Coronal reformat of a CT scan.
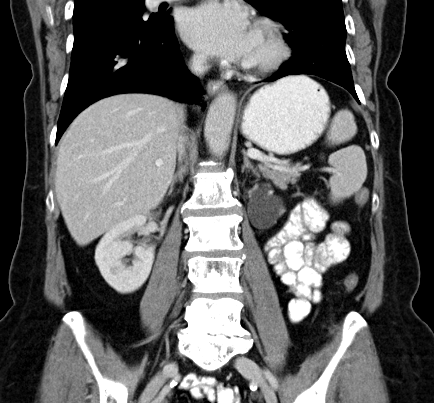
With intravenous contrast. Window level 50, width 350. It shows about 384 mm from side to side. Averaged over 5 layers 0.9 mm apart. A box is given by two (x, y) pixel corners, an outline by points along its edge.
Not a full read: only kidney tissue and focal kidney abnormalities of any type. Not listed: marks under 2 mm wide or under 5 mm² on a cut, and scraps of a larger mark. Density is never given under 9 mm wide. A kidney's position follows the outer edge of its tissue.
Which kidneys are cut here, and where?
The right renal parenchyma is at (93, 212)-(156, 295). Only the very edge of the left kidney is cut.
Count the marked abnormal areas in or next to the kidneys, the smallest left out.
None.
No lesion is recorded in the right kidney on this cut.